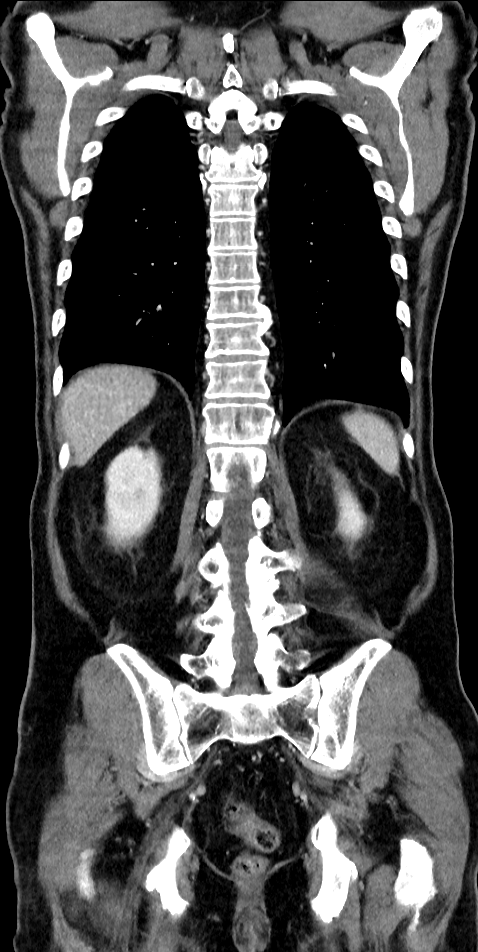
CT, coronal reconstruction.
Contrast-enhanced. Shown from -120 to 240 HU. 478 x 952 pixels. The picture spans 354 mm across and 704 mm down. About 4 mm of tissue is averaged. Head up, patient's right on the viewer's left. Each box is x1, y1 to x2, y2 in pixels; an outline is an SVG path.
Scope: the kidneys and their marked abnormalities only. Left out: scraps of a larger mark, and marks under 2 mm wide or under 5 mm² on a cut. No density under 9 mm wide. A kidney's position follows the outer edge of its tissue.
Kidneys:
The right renal parenchyma is at x1=104 y1=446 x2=162 y2=545. Left kidney tissue: x1=336 y1=487 x2=368 y2=541.
No focal abnormality is marked in either kidney on this image.